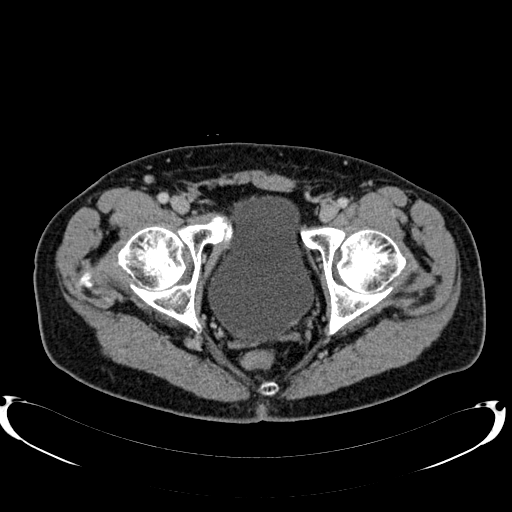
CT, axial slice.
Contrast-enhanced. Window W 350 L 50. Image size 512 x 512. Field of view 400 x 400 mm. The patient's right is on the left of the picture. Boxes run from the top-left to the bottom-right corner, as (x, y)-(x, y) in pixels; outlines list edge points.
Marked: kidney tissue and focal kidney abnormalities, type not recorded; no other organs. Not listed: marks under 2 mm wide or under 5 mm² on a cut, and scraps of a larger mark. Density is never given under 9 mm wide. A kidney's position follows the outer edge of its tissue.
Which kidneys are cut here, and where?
The slice lies below the level of the kidneys, by about 17 cm; no kidney tissue is cut.
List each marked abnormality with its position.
None.